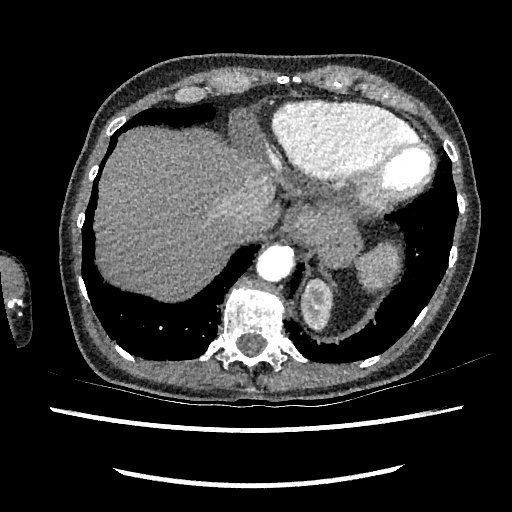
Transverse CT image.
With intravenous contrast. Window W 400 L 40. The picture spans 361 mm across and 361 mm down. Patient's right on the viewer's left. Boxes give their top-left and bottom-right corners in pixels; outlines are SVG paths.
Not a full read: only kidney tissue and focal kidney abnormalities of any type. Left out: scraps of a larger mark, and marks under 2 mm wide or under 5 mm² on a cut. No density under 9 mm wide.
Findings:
The right kidney is not seen on this cut. Left kidney tissue: x1=298 y1=277 x2=334 y2=332, at the level of its upper third.
No focal abnormality is recorded in the left kidney on this cut.